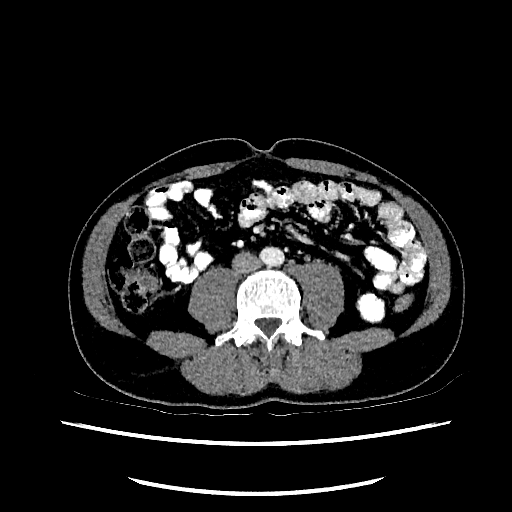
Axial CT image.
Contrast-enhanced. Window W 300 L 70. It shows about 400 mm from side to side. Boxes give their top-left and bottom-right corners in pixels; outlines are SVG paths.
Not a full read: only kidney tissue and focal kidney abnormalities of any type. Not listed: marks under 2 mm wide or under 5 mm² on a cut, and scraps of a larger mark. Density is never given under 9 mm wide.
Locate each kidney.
No kidney is on this slice, which lies less than 3 cm below the level of the kidneys.
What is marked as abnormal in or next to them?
None.